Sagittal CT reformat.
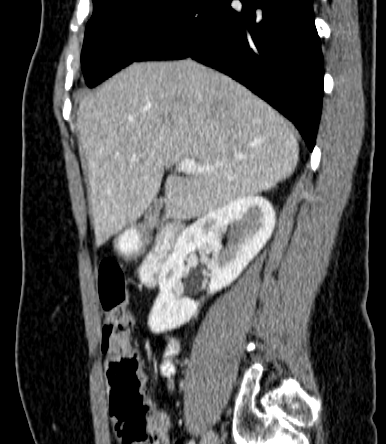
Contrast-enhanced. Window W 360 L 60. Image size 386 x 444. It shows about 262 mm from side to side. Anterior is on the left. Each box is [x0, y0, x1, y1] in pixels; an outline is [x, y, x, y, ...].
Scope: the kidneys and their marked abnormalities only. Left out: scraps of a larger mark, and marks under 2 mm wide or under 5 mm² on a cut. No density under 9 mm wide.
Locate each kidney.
Right kidney [146, 194, 278, 333].
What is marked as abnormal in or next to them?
No focal abnormality is marked in the right kidney on this image.